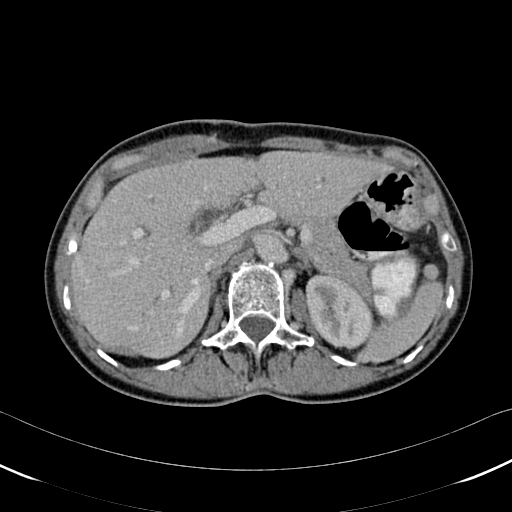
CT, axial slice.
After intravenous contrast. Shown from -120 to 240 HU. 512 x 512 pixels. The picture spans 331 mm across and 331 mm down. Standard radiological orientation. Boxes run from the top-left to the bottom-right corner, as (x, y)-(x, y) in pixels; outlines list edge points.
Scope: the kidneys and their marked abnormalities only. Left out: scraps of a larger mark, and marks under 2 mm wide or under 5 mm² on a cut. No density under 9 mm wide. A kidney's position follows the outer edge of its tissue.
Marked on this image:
The right kidney is not seen on this cut. The left renal parenchyma is at (304, 273)-(373, 350), at the level of its upper pole.
No lesion is recorded in the left kidney on this cut.